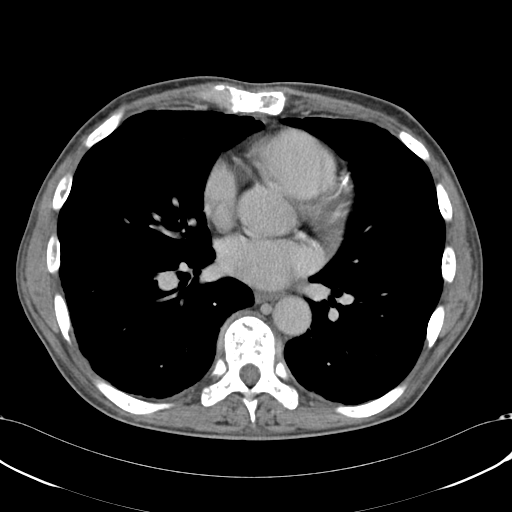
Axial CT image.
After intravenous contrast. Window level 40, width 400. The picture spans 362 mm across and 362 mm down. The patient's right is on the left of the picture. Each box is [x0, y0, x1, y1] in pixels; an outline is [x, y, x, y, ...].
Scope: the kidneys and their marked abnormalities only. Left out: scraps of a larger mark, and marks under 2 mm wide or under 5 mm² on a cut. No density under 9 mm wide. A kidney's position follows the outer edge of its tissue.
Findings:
This slice is about 11 cm above the level of the kidneys and shows no kidney.